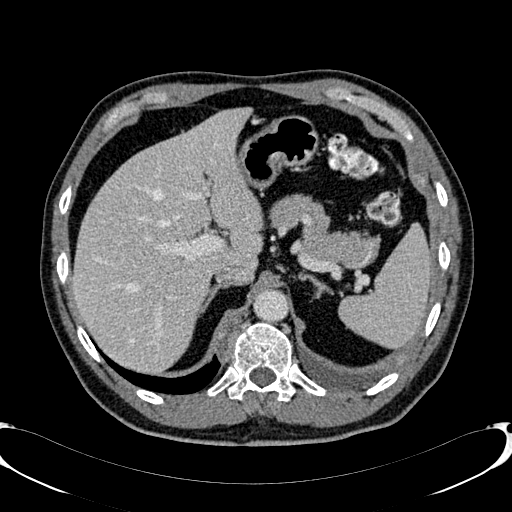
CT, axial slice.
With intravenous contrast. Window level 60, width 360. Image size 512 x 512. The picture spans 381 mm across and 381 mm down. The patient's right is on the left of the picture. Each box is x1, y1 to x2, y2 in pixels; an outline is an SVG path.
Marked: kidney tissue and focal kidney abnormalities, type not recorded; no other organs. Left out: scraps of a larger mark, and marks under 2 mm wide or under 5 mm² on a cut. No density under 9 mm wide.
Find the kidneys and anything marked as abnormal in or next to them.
No kidney is on this slice, which lies less than 3 cm above the level of the kidneys.